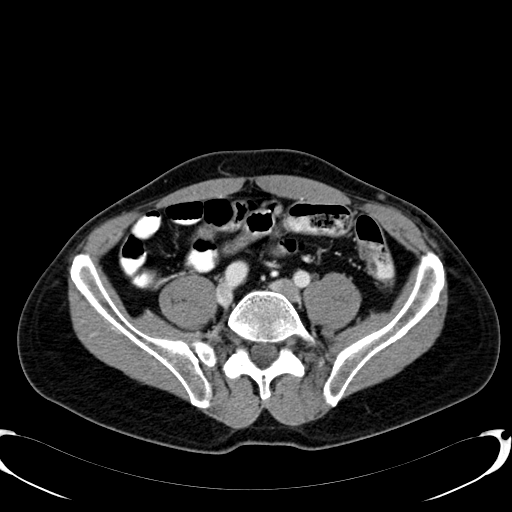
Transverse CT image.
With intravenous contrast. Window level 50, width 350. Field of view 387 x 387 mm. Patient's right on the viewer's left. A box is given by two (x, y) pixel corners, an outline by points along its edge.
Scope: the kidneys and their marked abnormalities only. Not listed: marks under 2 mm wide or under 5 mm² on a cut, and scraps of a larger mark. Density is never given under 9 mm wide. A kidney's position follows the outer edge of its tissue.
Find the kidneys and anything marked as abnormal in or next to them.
The slice lies below the level of the kidney, by about 10 cm; no kidney tissue is cut.